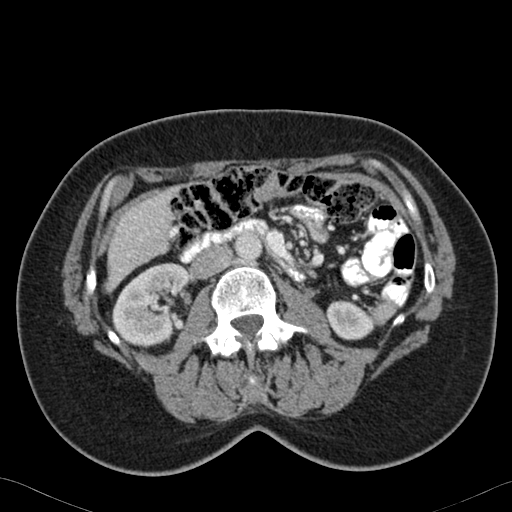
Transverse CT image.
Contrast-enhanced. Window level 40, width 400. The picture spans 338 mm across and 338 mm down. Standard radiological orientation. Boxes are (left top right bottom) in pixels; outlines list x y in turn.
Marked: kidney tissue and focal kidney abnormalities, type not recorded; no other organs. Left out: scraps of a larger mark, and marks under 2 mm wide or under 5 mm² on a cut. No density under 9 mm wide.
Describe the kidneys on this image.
Right kidney tissue: (111 262 190 348); the slice crosses its middle third. Left kidney tissue: (326 300 376 342); the slice crosses its lower third.
No abnormality is recorded in either kidney on this cut.